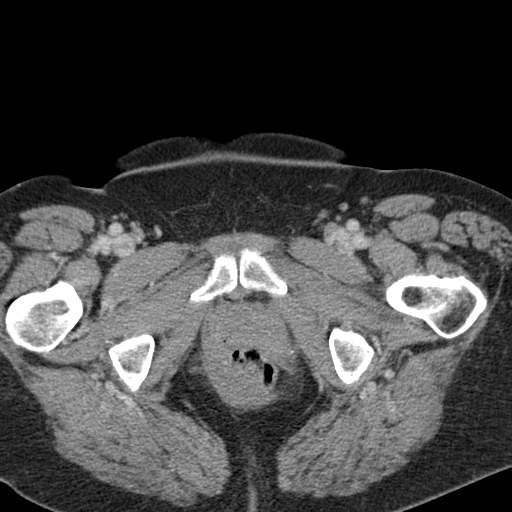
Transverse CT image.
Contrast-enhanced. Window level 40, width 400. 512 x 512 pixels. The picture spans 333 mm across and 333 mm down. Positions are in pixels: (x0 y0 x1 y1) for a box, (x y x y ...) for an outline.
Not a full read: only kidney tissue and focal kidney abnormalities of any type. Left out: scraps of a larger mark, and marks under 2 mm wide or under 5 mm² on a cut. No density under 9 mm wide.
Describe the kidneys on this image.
The slice lies below the level of the kidneys, by roughly 19 cm; no kidney tissue is cut.